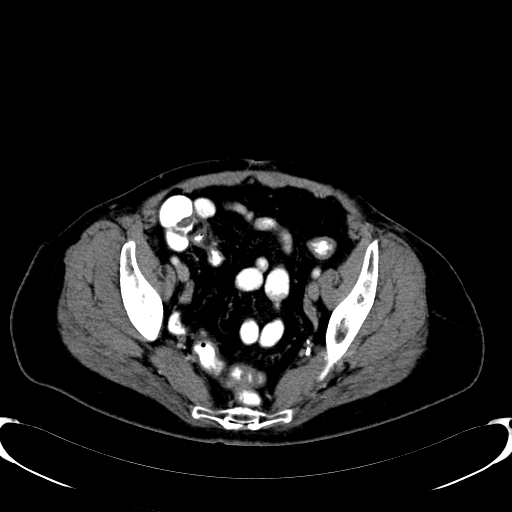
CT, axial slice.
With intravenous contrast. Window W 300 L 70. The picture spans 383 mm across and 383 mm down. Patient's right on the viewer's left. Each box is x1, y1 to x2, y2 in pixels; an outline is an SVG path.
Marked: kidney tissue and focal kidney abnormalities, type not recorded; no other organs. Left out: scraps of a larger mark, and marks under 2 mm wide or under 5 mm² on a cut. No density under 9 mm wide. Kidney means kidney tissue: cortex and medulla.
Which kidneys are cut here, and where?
This slice is roughly 11 cm below the level of the kidneys and shows no kidney.
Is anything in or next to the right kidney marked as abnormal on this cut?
No.
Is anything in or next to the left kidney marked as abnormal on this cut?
No.